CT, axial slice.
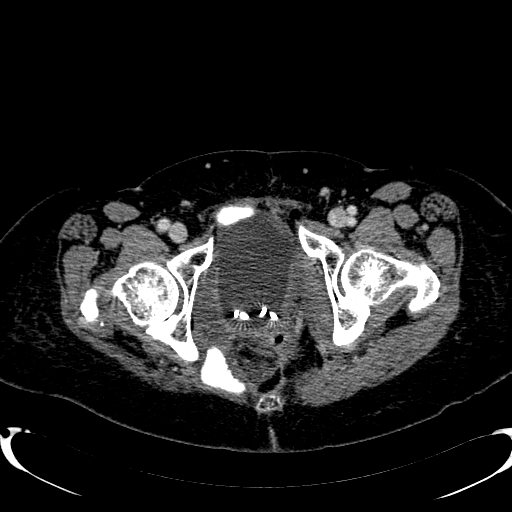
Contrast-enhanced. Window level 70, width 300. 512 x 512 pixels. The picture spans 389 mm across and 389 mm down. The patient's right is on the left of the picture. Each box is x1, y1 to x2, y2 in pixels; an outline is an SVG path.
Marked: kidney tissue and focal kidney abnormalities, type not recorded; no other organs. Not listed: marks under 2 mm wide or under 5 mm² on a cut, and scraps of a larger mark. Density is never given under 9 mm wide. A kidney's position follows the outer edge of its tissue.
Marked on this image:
No kidney is on this slice, which lies about 18 cm below the level of the kidneys.